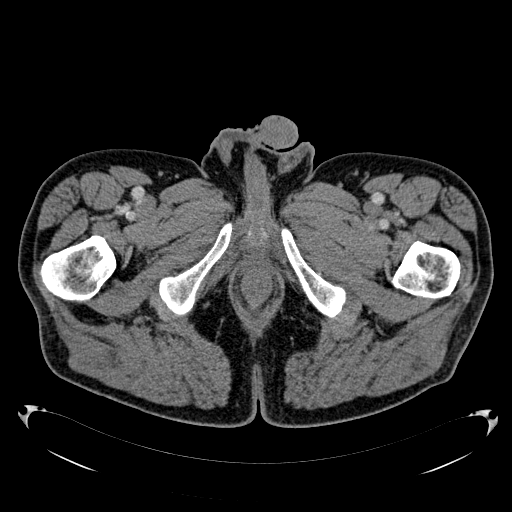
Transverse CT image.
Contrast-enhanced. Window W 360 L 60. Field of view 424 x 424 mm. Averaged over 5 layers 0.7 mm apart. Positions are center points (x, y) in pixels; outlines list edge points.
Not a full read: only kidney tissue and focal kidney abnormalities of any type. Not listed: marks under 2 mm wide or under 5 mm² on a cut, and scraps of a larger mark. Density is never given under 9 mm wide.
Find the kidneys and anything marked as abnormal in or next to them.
No kidney is on this slice, which lies about 24 cm below the level of the kidney.